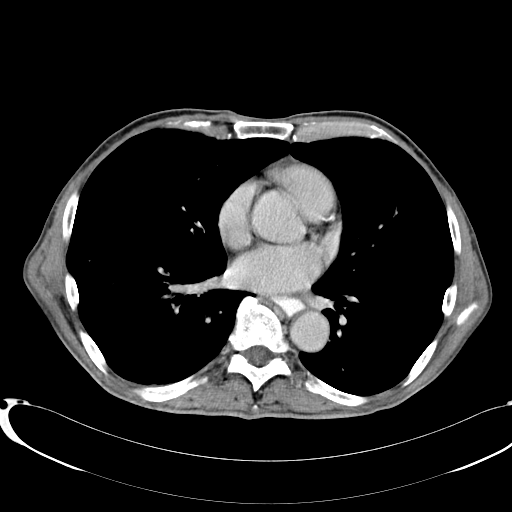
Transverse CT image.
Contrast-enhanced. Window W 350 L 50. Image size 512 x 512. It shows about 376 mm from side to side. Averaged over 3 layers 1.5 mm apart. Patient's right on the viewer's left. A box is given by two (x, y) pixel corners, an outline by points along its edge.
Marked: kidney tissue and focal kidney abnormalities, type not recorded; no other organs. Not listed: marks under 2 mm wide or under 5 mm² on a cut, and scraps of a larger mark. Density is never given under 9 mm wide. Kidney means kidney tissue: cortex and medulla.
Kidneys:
No kidney is on this slice, which lies about 10 cm above the level of the kidneys.